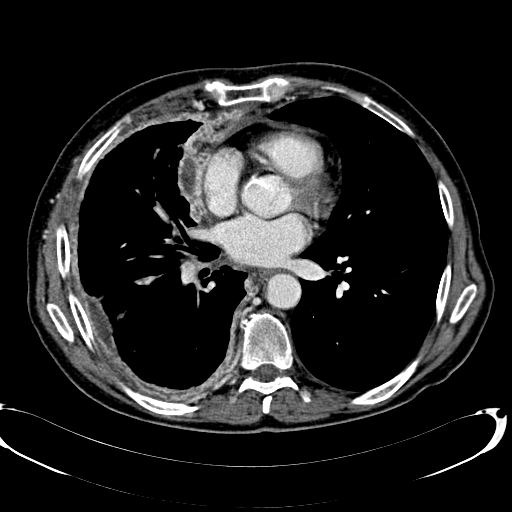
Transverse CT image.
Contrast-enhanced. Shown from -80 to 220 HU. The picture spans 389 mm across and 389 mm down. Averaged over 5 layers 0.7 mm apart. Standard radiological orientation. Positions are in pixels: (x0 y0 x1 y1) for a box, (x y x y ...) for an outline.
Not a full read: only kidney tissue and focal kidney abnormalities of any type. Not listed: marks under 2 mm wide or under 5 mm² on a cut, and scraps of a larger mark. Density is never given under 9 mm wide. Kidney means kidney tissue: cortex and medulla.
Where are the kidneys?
This slice is roughly 12 cm above the level of the kidney and shows no kidney.
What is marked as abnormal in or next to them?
None.